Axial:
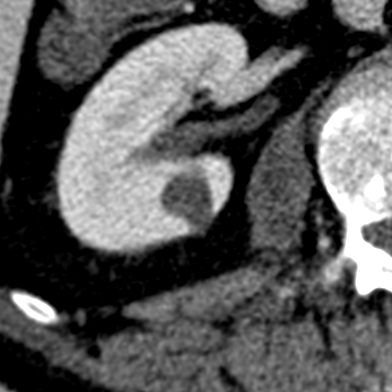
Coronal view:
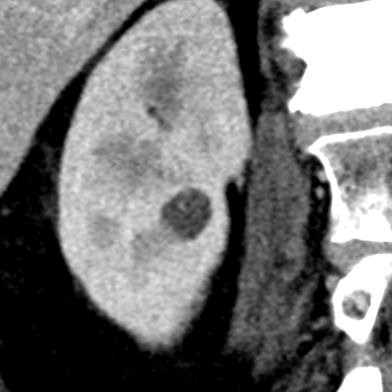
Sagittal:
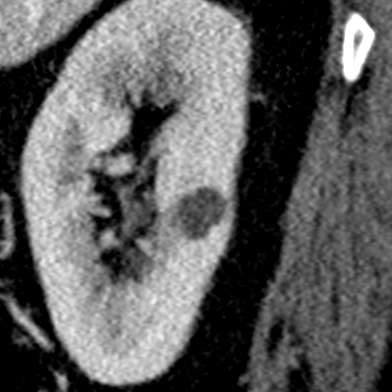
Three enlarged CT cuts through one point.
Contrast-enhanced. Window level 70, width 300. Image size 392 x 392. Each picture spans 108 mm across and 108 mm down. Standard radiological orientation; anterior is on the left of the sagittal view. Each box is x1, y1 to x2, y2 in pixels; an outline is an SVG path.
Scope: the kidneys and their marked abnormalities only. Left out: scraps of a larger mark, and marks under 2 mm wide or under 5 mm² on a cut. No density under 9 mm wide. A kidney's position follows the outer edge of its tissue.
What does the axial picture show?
Right kidney tissue: outline M188 26H223L234 29L246 42L247 59L239 77L232 84L218 90L209 88L190 90L173 101L160 121L161 143L156 152L173 157L202 153H217L226 157L231 171L230 185L224 203L213 213L212 196L204 172L196 168L185 169L167 183L162 190L160 199L165 210L185 221L193 229L191 233L173 239L166 244L118 247L115 249L88 246L66 227L57 202L60 162L70 128L92 90L120 60L143 45Z, at the level of its mid portion.
[{"finding": "focal abnormality", "kidney": "right", "site": "posteromedial part", "size": "18 x 14 mm", "density": "attenuation near 15 HU, near water density", "location": "x1=158 y1=166 x2=214 y2=233"}]
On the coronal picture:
Right kidney x1=53 y1=0 x2=256 y2=347.
[{"finding": "focal abnormality", "kidney": "right", "site": "medial mid portion", "size": "15 x 14 mm", "location": "x1=158 y1=186 x2=214 y2=243"}]
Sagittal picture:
Right kidney tissue: outline M128 0H208L229 11L240 22L251 44V51L247 59V119L244 125L243 144L235 168V182L230 202H226L215 189L201 187L191 193L181 195L172 204L165 218V223L178 229L186 238L202 240L214 226L231 216L232 224L227 250L204 287L198 303L193 328L180 353L170 366L153 380L130 386H109L97 382L87 375L53 325L46 290L28 233V217L19 174L28 134L75 51L99 21Z.
[{"finding": "focal abnormality", "kidney": "right", "site": "posterior mid portion", "size": "18 x 14 mm", "location": "x1=162 y1=184 x2=230 y2=243"}]
Axial x1=158 y1=166 x2=214 y2=233, coronal x1=158 y1=186 x2=214 y2=243 and sagittal x1=162 y1=184 x2=230 y2=243 show the same focal abnormality: right kidney, posteromedial mid portion, transverse 14 mm, AP 18 mm, craniocaudal 15 mm.